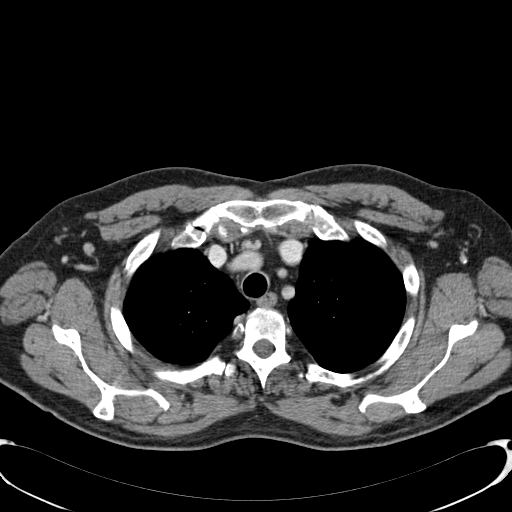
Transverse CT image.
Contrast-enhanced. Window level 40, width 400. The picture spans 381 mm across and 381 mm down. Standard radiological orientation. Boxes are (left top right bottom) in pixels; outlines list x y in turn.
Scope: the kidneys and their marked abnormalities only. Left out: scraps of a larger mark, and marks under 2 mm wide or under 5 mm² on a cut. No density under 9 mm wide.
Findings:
No kidney is on this slice, which lies roughly 25 cm above the level of the kidneys.